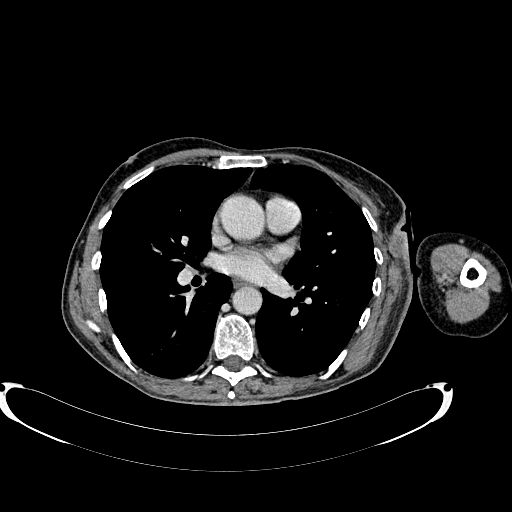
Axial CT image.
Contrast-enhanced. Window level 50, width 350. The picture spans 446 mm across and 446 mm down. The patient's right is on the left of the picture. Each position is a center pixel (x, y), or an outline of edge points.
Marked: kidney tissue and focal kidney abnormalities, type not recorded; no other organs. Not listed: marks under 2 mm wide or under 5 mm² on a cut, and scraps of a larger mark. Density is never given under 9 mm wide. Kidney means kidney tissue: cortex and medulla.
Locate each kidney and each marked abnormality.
The slice lies above the level of the kidneys, by about 14 cm; no kidney tissue is cut.